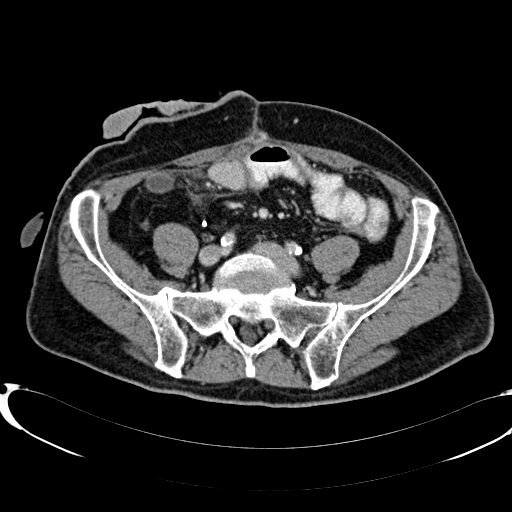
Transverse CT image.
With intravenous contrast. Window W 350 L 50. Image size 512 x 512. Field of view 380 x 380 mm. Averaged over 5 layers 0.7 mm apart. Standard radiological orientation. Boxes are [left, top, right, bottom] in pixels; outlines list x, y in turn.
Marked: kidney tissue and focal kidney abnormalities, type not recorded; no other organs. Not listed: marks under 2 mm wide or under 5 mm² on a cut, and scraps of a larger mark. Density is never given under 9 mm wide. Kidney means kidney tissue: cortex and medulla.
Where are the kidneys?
This slice is roughly 4 cm below the level of the kidney and shows no kidney.
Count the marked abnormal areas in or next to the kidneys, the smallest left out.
None.